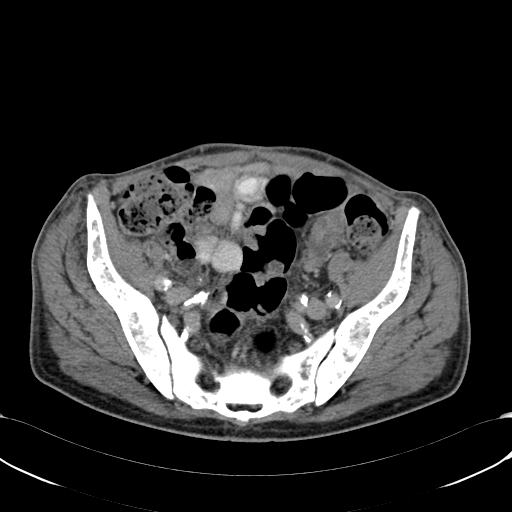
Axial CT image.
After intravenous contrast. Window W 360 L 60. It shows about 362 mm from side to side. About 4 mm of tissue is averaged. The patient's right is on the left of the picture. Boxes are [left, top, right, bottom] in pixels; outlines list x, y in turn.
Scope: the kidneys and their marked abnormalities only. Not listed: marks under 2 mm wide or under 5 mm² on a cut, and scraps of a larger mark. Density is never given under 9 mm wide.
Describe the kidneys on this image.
This slice is about 9 cm below the level of the kidneys and shows no kidney.